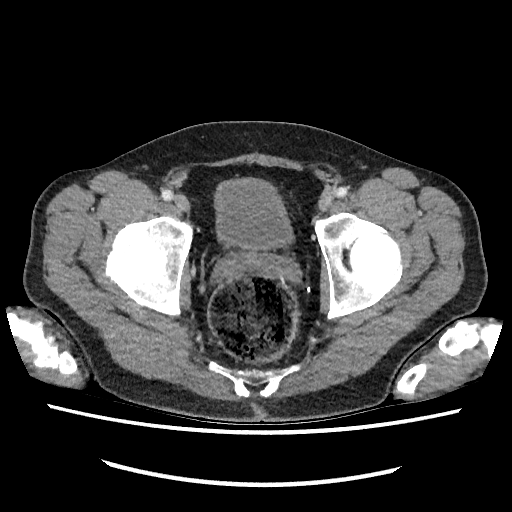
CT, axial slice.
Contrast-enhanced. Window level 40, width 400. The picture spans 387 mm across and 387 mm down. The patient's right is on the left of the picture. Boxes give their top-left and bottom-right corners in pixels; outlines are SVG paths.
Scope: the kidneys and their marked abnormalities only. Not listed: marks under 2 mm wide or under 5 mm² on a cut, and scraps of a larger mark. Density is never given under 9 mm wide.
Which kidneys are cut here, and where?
The slice lies below the level of the kidney, by roughly 17 cm; no kidney tissue is cut.
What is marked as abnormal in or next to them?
None.